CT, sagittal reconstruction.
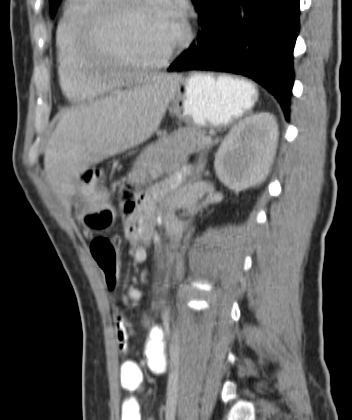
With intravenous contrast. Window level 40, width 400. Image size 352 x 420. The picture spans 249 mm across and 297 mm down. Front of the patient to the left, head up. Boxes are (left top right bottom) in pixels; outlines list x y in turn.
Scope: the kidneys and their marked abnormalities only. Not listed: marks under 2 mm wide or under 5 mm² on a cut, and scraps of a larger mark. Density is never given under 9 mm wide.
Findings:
Left kidney (213 110 281 193).
The left kidney shows no marked focal abnormality here.